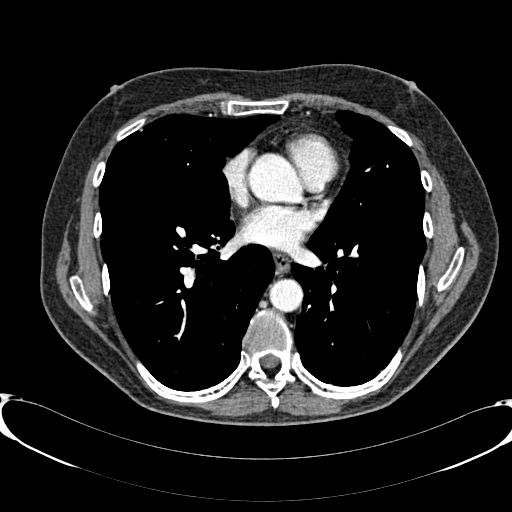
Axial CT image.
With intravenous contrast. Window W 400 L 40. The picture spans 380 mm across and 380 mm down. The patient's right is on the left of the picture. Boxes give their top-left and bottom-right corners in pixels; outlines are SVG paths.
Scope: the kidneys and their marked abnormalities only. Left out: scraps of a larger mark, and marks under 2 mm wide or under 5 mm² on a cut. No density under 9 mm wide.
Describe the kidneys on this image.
This slice is roughly 15 cm above the level of the kidneys and shows no kidney.